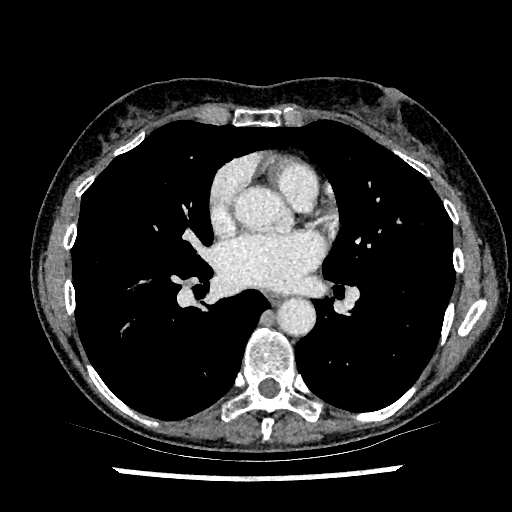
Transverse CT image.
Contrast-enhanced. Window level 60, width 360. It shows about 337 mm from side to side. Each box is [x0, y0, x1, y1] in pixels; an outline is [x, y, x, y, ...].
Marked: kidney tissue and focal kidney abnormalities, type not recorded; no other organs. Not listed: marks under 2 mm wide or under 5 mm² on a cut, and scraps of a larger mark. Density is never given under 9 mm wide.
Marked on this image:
No kidney is on this slice, which lies about 12 cm above the level of the kidneys.